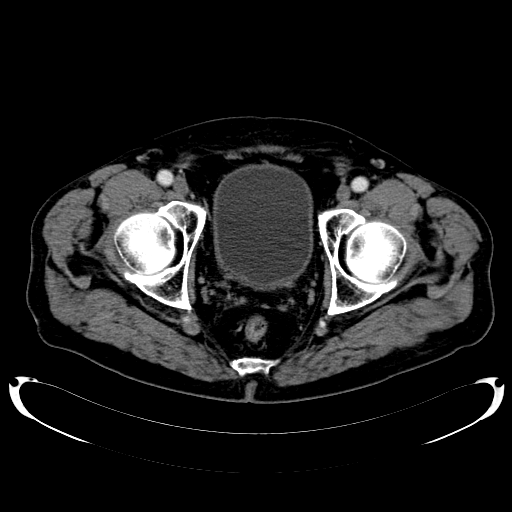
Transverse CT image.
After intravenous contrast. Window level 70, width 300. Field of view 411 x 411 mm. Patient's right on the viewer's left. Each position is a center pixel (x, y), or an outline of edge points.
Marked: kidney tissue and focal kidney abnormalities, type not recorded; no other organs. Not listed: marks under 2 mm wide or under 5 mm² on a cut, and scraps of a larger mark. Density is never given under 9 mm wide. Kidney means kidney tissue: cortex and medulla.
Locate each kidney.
The slice lies below the level of the kidneys, by roughly 14 cm; no kidney tissue is cut.
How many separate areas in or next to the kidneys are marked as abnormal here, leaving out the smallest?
None.